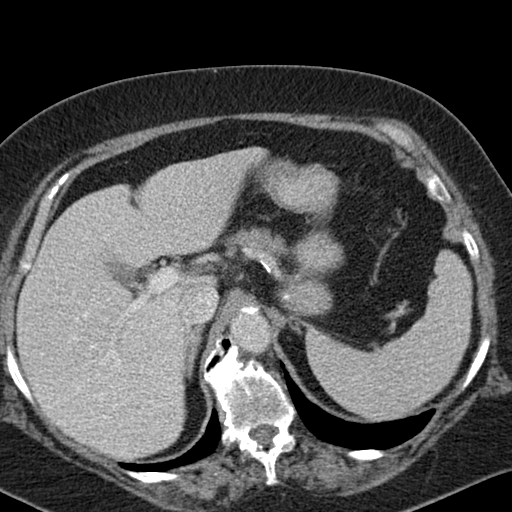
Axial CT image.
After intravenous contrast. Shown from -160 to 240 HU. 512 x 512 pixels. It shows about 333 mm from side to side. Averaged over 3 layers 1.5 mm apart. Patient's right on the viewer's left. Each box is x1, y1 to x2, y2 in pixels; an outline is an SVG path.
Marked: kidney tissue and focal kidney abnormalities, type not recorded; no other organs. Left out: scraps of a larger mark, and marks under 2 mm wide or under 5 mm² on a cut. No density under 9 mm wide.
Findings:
This slice is less than 3 cm above the level of the kidneys and shows no kidney.